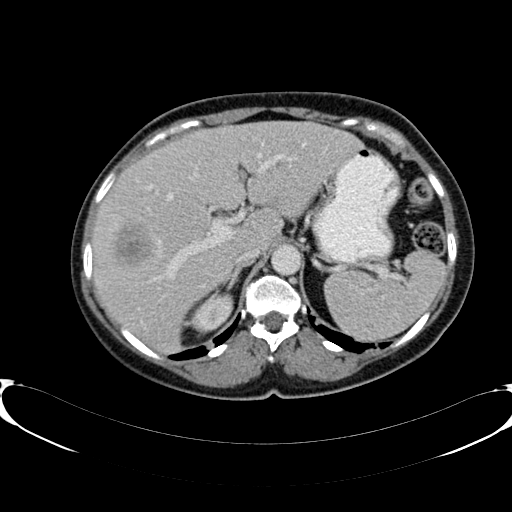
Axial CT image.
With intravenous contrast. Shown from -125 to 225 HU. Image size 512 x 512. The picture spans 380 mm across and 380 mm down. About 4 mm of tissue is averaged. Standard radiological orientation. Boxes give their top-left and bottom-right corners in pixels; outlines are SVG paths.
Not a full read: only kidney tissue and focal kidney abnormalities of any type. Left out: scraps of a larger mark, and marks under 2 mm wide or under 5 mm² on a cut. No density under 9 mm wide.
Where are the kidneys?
The right renal parenchyma is at x1=188 y1=293 x2=234 y2=332; the slice crosses its upper pole. No left kidney on this image.
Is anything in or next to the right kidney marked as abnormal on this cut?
No. No focal abnormality is marked in the right kidney on this image.
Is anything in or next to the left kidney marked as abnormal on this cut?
No.